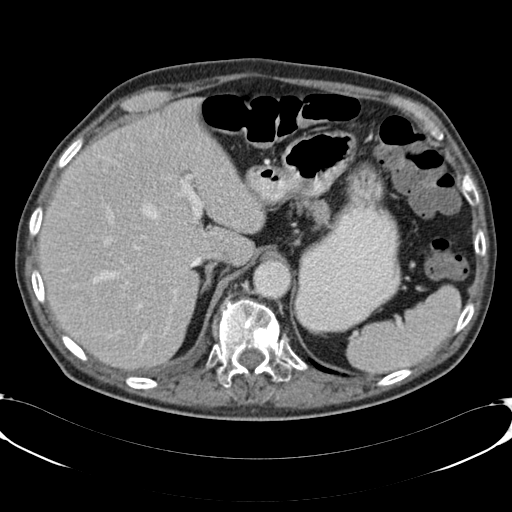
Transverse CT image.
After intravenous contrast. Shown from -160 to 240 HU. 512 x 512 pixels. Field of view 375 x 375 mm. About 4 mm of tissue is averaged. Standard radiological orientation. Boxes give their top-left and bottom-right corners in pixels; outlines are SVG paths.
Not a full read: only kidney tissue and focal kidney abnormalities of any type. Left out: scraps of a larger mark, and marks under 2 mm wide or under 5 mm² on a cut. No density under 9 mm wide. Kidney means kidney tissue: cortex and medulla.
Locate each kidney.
This slice is less than 3 cm above the level of the kidneys and shows no kidney.
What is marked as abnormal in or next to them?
None.